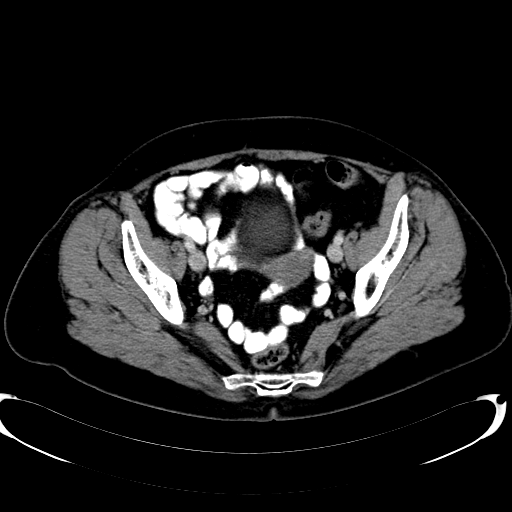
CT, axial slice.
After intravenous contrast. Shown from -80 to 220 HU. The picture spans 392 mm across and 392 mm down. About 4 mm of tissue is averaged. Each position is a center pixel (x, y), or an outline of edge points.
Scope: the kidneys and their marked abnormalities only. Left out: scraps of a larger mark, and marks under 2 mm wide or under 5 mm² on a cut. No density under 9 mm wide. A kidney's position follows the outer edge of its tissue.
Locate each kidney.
The slice lies below the level of the kidneys, by roughly 11 cm; no kidney tissue is cut.
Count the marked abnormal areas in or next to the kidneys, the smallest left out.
None.